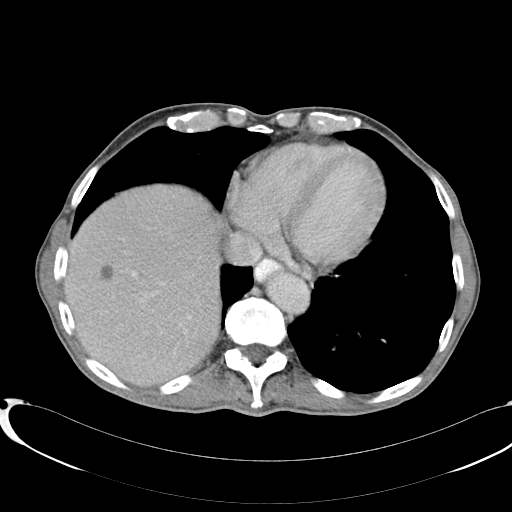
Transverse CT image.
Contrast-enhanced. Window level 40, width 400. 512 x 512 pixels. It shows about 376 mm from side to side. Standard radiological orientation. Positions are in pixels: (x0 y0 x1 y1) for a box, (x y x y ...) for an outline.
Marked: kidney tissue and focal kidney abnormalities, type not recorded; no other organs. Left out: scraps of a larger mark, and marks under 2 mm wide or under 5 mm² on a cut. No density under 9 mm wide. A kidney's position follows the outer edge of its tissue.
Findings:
This slice is about 4 cm above the level of the kidneys and shows no kidney.